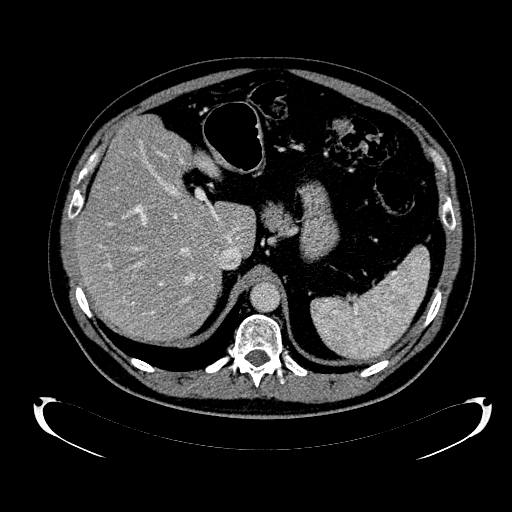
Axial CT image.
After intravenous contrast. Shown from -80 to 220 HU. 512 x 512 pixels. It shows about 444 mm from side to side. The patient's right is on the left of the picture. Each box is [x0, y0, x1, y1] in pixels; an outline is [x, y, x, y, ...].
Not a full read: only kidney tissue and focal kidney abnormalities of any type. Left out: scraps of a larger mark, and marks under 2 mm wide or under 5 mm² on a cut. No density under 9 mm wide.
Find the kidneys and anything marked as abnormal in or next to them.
This slice is less than 3 cm above the level of the kidneys and shows no kidney.